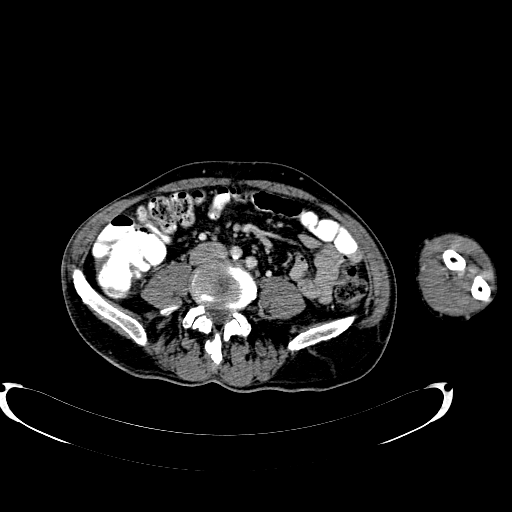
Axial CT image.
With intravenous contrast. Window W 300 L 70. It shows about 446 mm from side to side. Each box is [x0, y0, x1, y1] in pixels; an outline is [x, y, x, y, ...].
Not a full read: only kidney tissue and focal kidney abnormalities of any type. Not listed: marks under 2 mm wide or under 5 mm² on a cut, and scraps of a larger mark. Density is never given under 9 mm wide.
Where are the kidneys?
This slice is less than 3 cm below the level of the kidneys and shows no kidney.
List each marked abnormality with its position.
None.